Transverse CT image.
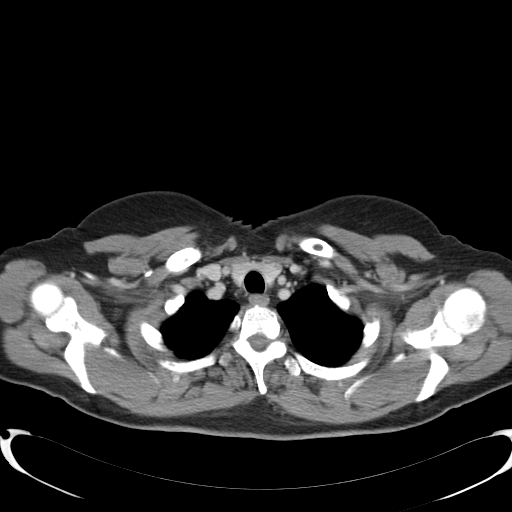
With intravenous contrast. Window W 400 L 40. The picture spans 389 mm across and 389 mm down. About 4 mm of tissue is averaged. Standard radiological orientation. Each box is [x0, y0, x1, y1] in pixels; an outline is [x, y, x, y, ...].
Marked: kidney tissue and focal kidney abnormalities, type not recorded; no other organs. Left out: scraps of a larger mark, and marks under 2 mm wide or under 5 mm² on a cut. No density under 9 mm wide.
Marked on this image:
No kidney is on this slice, which lies about 23 cm above the level of the kidneys.